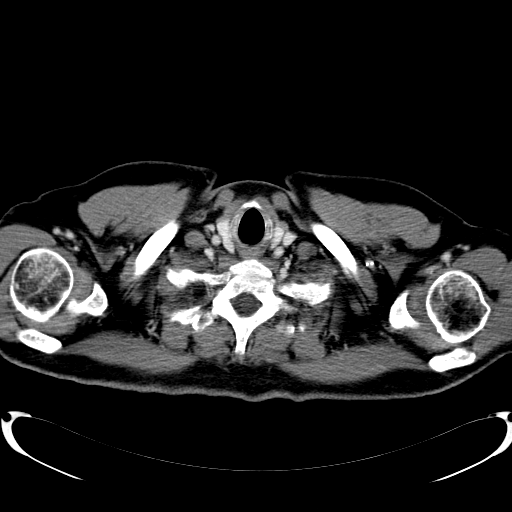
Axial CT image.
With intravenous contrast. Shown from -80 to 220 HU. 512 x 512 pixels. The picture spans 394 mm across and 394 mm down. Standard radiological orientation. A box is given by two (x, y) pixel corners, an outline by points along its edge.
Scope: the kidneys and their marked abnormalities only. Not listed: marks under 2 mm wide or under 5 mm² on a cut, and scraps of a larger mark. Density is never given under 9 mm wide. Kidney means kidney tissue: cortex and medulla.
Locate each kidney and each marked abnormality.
No kidney is on this slice, which lies about 26 cm above the level of the kidneys.